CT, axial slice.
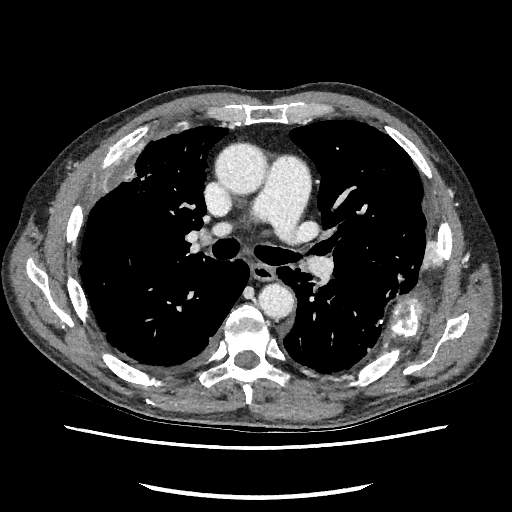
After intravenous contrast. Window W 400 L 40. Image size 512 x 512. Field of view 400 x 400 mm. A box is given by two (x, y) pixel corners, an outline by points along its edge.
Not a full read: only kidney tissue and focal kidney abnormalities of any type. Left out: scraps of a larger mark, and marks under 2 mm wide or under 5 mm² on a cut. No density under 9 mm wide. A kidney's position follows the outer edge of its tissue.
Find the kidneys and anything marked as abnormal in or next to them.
This slice is about 13 cm above the level of the kidneys and shows no kidney.